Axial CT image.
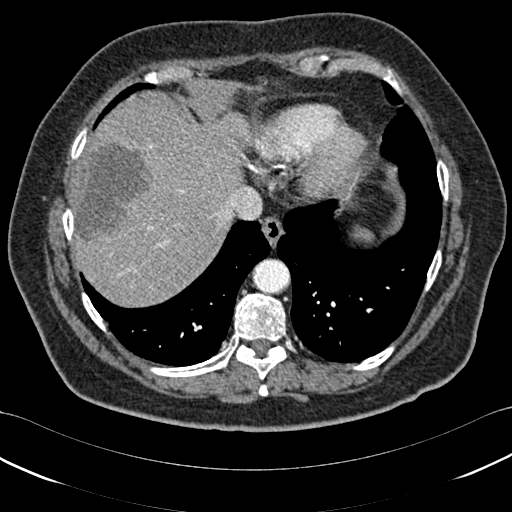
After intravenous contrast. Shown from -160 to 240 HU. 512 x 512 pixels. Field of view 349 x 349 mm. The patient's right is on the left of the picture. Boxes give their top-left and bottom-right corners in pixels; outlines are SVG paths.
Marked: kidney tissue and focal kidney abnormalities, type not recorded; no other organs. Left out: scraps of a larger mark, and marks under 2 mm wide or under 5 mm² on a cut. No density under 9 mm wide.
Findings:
The slice lies above the level of the kidneys, by about 4 cm; no kidney tissue is cut.